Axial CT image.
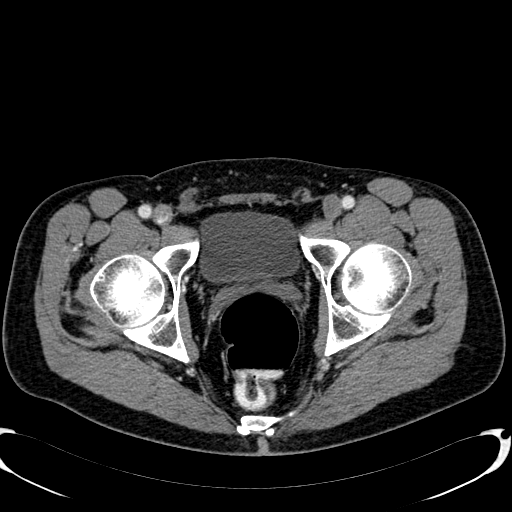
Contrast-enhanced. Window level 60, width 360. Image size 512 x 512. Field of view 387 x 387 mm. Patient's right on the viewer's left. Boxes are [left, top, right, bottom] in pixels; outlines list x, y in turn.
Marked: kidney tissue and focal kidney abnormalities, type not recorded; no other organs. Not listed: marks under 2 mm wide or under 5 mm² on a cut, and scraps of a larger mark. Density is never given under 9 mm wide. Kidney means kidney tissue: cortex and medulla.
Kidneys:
No kidney is on this slice, which lies roughly 22 cm below the level of the kidney.